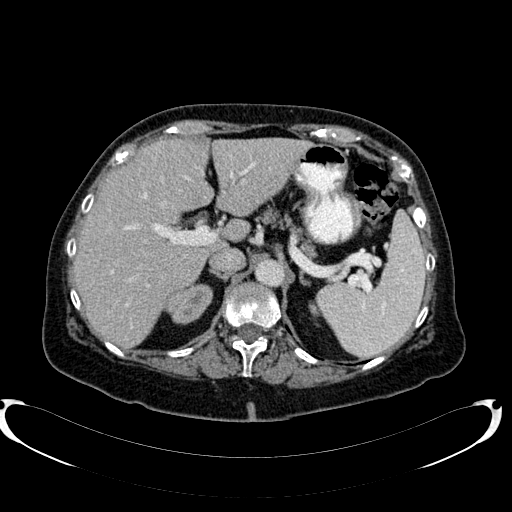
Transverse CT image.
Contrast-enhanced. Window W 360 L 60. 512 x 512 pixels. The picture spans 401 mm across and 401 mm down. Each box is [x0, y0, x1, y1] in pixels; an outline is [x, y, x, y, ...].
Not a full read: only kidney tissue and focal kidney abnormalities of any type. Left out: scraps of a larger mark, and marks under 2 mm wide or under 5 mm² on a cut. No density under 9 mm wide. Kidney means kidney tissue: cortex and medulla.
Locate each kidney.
Right kidney [165, 283, 214, 325], cut through its upper pole. Left kidney tissue: [307, 301, 320, 319].
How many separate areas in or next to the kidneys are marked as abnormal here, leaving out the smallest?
None.
No focal abnormality is marked in either kidney on this image.